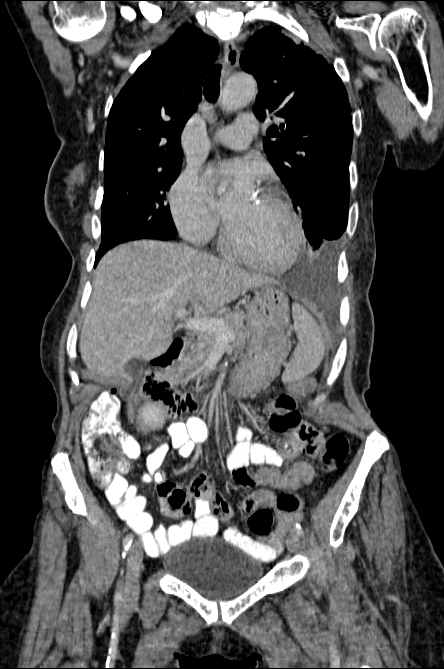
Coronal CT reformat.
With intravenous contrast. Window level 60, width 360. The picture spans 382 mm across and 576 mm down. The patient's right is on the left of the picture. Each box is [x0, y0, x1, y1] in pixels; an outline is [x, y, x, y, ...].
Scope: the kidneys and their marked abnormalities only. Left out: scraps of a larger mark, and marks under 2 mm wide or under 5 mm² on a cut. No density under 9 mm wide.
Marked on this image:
Right kidney [137, 401, 167, 431]. The left kidney is not seen on this cut.
No lesion is recorded in the right kidney on this cut.